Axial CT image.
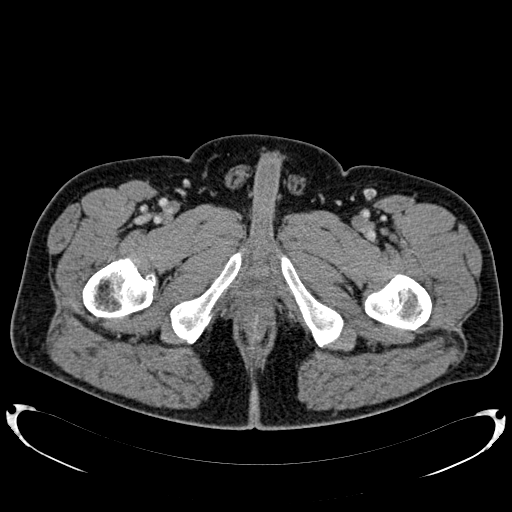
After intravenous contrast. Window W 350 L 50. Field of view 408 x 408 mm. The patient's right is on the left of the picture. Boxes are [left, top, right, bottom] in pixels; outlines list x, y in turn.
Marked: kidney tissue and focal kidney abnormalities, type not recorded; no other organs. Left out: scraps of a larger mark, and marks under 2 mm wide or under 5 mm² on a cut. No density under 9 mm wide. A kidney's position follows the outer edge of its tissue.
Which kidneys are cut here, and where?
The slice lies below the level of the kidneys, by roughly 20 cm; no kidney tissue is cut.
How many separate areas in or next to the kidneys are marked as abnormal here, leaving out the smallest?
None.